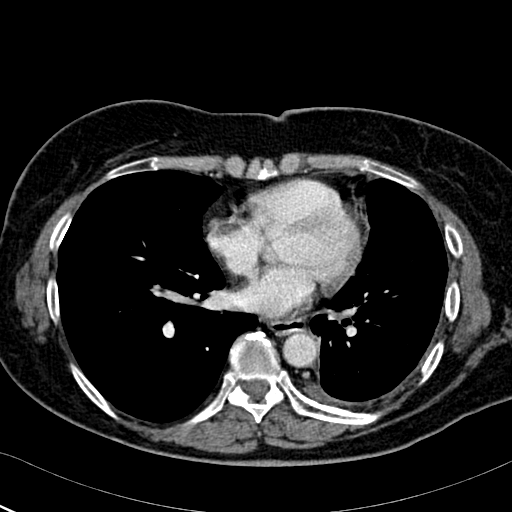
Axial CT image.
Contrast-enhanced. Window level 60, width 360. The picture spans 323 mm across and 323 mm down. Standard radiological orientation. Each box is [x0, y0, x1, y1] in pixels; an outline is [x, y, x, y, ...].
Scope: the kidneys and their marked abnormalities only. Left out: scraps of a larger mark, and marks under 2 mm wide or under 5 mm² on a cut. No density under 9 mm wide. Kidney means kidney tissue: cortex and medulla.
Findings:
The slice lies above the level of the kidneys, by roughly 11 cm; no kidney tissue is cut.